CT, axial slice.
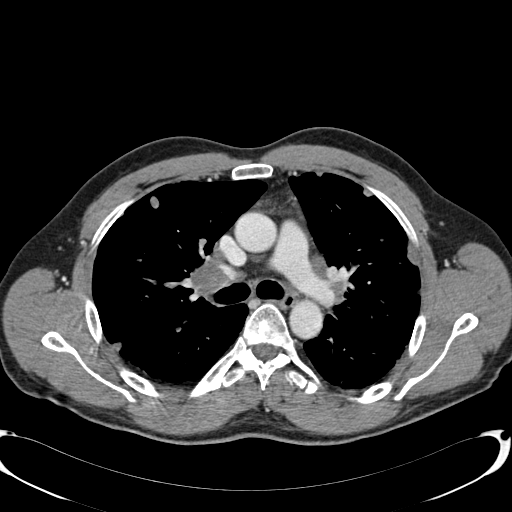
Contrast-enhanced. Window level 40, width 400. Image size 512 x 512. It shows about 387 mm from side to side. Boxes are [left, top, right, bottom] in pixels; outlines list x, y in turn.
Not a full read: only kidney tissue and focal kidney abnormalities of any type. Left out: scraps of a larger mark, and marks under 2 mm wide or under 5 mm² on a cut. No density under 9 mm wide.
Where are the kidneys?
The slice lies above the level of the kidney, by roughly 15 cm; no kidney tissue is cut.
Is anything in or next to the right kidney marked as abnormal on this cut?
No.
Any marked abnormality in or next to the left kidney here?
No.